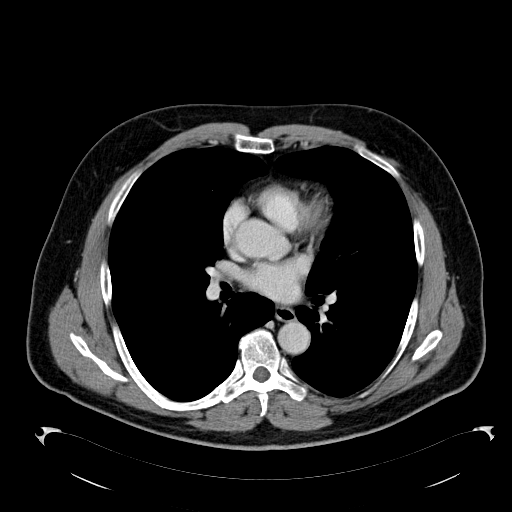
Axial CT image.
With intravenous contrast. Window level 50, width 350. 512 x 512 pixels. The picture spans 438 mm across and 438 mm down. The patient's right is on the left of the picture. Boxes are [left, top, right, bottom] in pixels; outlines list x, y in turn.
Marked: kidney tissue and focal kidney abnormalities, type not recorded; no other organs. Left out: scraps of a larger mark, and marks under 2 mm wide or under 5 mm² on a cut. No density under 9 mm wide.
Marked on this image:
The slice lies above the level of the kidneys, by about 14 cm; no kidney tissue is cut.